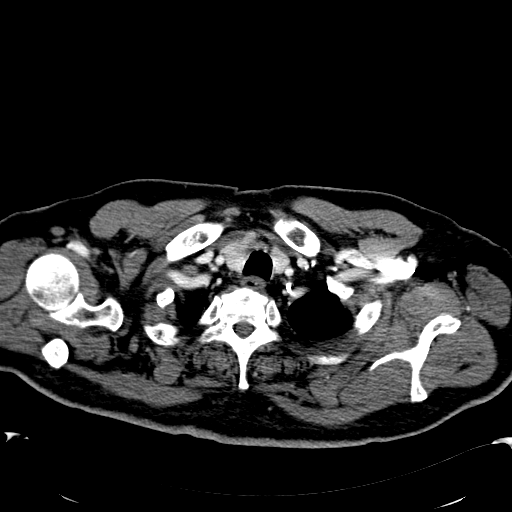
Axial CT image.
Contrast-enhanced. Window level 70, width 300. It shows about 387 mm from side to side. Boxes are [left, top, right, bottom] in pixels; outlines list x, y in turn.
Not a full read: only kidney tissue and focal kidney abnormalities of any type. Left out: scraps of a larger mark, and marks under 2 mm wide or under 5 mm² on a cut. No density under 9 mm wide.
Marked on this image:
No kidney is on this slice, which lies roughly 25 cm above the level of the kidneys.